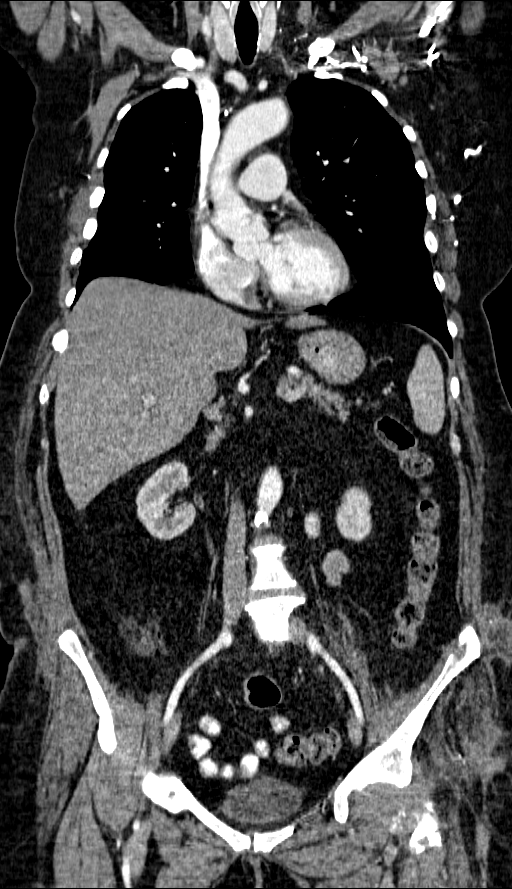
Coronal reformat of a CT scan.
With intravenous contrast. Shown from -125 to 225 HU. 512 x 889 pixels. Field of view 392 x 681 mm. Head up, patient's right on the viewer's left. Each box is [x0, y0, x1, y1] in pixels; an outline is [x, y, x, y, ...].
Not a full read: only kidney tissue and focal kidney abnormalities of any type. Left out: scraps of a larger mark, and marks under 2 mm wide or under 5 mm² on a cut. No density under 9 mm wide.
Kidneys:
Right kidney tissue: outline [168, 462, 182, 462, 186, 468, 190, 482, 187, 488, 176, 488, 170, 495, 168, 499, 168, 505, 164, 511, 166, 516, 174, 517, 175, 510, 180, 507, 184, 507, 187, 504, 193, 504, 196, 512, 195, 521, 188, 529, 169, 541, 161, 541, 151, 535, 147, 528, 140, 521, 138, 517, 138, 506, 136, 496, 145, 482, 164, 464]. Left kidney tissue: outline [358, 486, 363, 486, 370, 500, 371, 505, 369, 507, 368, 512, 372, 518, 372, 523, 370, 525, 368, 532, 360, 541, 350, 541, 339, 528, 339, 526, 336, 523, 336, 518, 338, 516, 339, 508, 342, 507, 345, 502, 345, 492, 348, 488, 356, 488].
No focal abnormality is marked in either kidney on this image.